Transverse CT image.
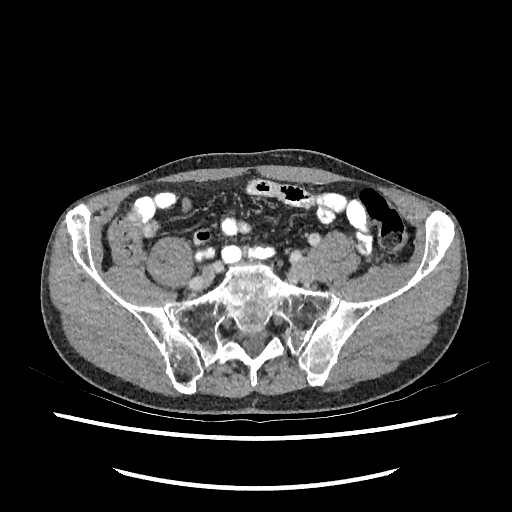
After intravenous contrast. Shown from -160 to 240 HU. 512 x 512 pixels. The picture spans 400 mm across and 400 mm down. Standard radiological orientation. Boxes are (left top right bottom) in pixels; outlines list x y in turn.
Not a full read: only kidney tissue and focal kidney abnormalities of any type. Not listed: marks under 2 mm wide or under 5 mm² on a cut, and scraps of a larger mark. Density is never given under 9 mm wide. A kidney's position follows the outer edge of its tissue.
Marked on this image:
This slice is roughly 9 cm below the level of the kidneys and shows no kidney.